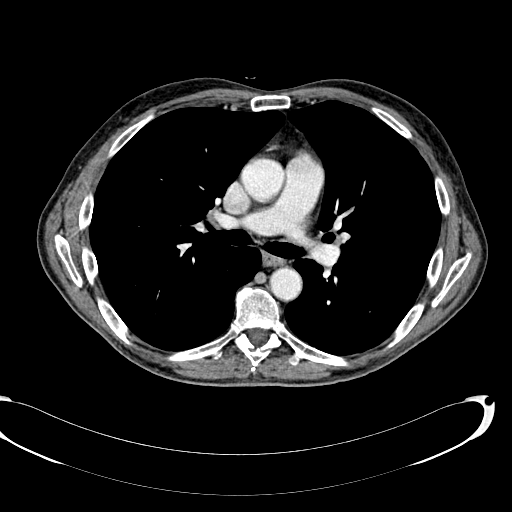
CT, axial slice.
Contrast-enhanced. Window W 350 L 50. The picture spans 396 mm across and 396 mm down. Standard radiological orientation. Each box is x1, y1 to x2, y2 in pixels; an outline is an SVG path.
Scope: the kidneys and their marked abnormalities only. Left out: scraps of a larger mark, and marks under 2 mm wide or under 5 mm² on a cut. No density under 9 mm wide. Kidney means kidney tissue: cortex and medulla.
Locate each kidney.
No kidney is on this slice, which lies about 14 cm above the level of the kidney.
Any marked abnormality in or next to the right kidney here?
No.
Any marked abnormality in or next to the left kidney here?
No.